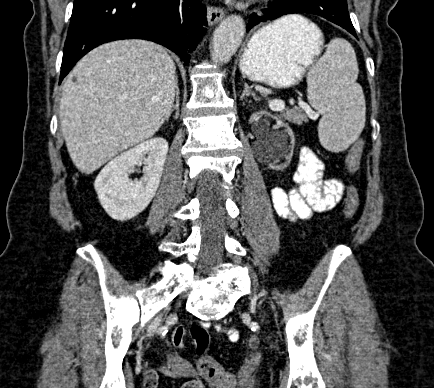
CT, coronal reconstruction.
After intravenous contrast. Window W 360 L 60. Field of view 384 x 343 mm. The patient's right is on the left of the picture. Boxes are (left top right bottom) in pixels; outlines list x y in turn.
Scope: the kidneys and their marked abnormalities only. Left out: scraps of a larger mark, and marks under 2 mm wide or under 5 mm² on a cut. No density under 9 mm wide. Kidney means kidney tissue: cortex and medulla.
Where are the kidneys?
Right kidney (92 136 170 223). Left kidney tissue: in three parts, (249 110 275 121), outline (290 147 294 147 293 149 293 156 290 164 287 165 284 169 271 169 269 167 270 163 274 163 277 165 283 165 285 163 286 157 289 152) and outline (274 117 280 118 292 129 295 139 294 145 291 142 291 136 289 132 284 127 281 127).
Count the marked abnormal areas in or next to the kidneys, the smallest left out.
None.
No focal abnormality is marked in either kidney on this image.